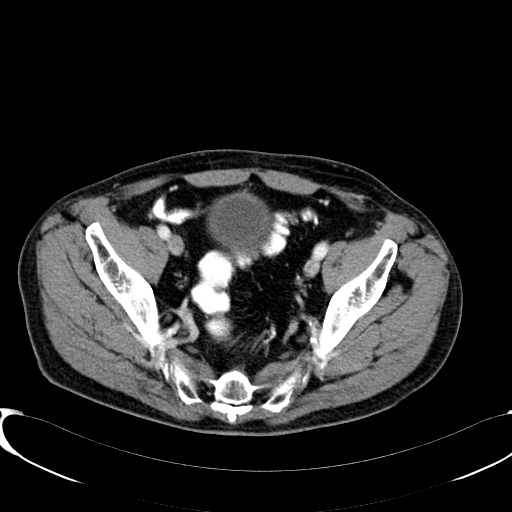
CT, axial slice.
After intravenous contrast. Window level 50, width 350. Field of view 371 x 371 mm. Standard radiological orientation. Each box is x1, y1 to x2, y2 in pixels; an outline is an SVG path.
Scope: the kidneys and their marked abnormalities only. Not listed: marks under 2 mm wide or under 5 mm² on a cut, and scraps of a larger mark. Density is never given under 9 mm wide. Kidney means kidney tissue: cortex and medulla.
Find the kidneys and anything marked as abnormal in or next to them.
No kidney is on this slice, which lies about 13 cm below the level of the kidneys.